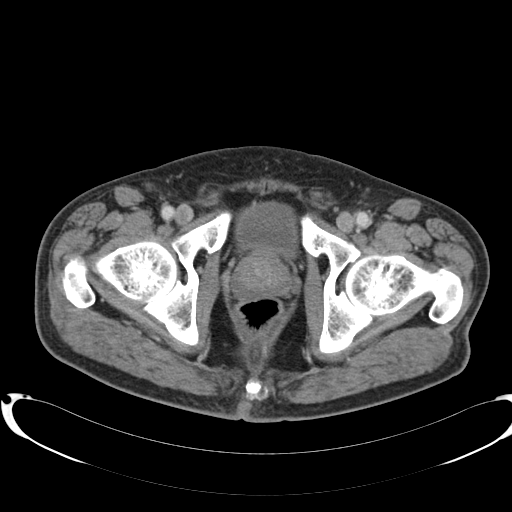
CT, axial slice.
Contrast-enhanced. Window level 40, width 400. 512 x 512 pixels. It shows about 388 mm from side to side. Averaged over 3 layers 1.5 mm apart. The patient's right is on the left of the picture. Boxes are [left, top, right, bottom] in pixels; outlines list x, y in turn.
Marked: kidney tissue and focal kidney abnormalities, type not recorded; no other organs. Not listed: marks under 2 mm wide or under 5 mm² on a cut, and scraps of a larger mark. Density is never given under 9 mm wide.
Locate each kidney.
No kidney is on this slice, which lies about 16 cm below the level of the kidneys.
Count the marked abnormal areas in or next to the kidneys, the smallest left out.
None.